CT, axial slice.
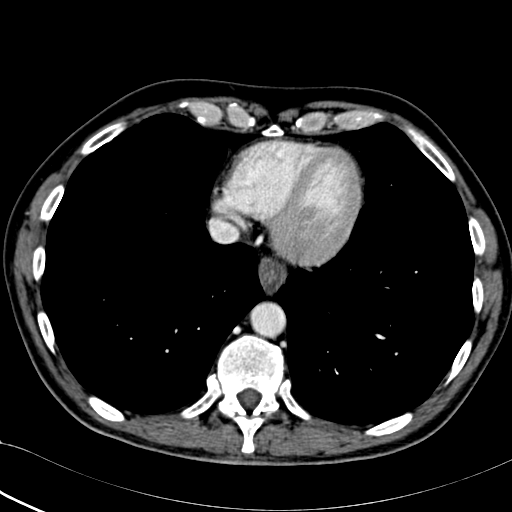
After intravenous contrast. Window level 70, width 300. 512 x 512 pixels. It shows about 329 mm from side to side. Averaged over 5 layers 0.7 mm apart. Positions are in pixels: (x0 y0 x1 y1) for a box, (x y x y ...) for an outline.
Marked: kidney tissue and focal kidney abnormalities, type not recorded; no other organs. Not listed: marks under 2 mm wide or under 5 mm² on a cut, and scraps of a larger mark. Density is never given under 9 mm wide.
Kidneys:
The slice lies above the level of the kidney, by roughly 6 cm; no kidney tissue is cut.